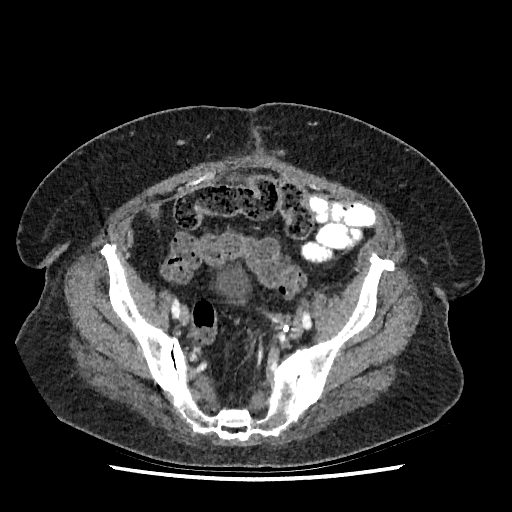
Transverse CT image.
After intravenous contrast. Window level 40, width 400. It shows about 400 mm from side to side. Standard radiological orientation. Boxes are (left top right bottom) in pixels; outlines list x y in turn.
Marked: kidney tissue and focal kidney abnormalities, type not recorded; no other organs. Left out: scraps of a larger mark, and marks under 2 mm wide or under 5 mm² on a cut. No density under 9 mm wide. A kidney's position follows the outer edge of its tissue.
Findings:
The slice lies below the level of the kidneys, by roughly 8 cm; no kidney tissue is cut.